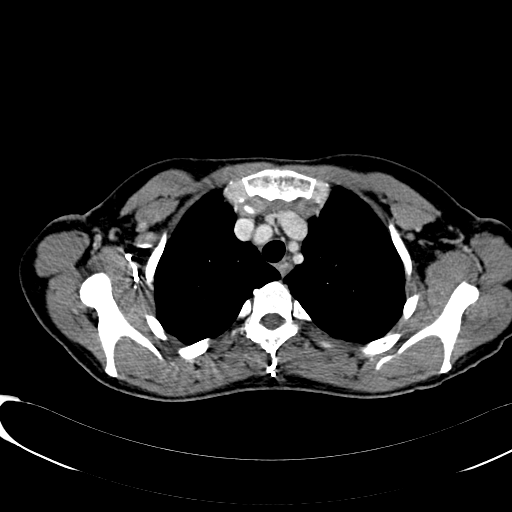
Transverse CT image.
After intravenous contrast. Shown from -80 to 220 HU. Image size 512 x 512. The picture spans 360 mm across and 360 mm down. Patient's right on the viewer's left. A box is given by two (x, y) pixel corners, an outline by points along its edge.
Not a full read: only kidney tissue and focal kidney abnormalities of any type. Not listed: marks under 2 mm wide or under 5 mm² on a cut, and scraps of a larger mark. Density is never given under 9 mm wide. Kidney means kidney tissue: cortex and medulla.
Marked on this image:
This slice is roughly 21 cm above the level of the kidneys and shows no kidney.